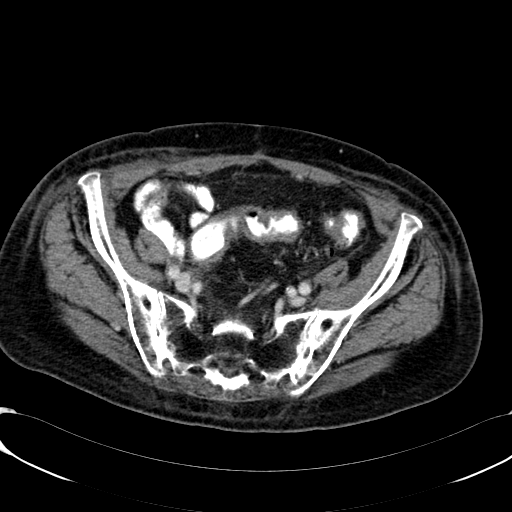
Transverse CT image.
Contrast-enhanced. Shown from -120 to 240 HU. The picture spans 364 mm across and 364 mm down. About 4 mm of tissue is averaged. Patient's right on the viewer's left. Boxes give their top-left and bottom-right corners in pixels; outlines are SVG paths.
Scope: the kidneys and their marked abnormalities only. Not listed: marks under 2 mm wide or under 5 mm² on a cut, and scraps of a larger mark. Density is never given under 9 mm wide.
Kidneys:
This slice is roughly 7 cm below the level of the kidneys and shows no kidney.